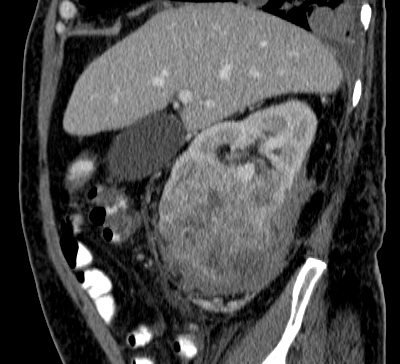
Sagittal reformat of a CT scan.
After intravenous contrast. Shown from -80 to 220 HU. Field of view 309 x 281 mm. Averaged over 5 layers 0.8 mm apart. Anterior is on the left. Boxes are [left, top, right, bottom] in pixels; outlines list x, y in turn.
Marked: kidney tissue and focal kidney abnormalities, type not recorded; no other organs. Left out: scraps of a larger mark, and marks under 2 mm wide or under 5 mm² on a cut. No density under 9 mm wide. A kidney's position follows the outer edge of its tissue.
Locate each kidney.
Right kidney tissue: outline [289, 100, 300, 100, 306, 103, 316, 115, 317, 123, 314, 140, 303, 162, 305, 173, 300, 172, 296, 176, 290, 189, 276, 193, 275, 190, 279, 187, 278, 187, 255, 186, 259, 182, 257, 179, 263, 176, 260, 172, 270, 171, 273, 166, 271, 158, 262, 150, 258, 140, 253, 142, 245, 149, 239, 146, 236, 148, 226, 145, 221, 146, 215, 154, 221, 163, 205, 163, 192, 169, 181, 169, 177, 172, 177, 175, 174, 177, 174, 180, 169, 185, 166, 185, 171, 173, 170, 170, 175, 161, 186, 150, 196, 136, 203, 130, 219, 122, 243, 120, 251, 113, 257, 111, 262, 107, 269, 107, 271, 105, 283, 103].
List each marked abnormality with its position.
The right kidney has an abnormality of 138 x 112 mm, outline [203, 163, 254, 163, 256, 172, 263, 175, 257, 180, 259, 181, 255, 185, 258, 187, 279, 187, 274, 192, 275, 192, 280, 192, 290, 188, 293, 183, 293, 179, 299, 172, 303, 172, 306, 175, 307, 179, 311, 181, 308, 184, 308, 186, 314, 194, 311, 197, 304, 198, 299, 204, 298, 207, 300, 213, 295, 223, 297, 241, 294, 243, 297, 247, 293, 247, 288, 250, 292, 254, 287, 256, 287, 262, 284, 268, 279, 273, 279, 276, 273, 278, 272, 282, 268, 286, 263, 286, 259, 292, 247, 292, 244, 294, 219, 294, 213, 296, 196, 296, 193, 295, 193, 292, 197, 292, 199, 291, 198, 290, 194, 290, 192, 288, 180, 285, 180, 281, 183, 280, 184, 278, 179, 274, 171, 274, 167, 278, 167, 280, 160, 278, 159, 276, 160, 273, 157, 270, 158, 265, 163, 263, 160, 262, 158, 238, 162, 234, 156, 228, 160, 226, 157, 225, 160, 220, 160, 204, 170, 197, 163, 191, 165, 185, 169, 184, 174, 179, 174, 175, 177, 173, 178, 170, 193, 168]; average density 60 HU, darker than the nearby kidney tissue (about 90 HU).